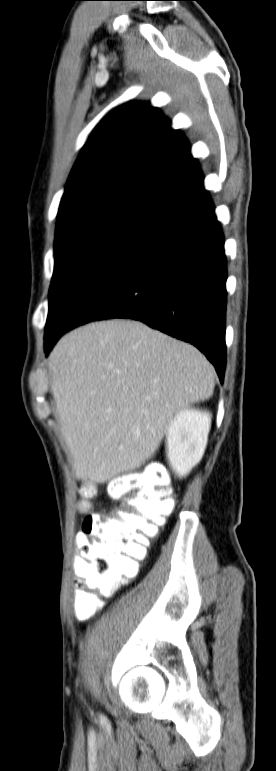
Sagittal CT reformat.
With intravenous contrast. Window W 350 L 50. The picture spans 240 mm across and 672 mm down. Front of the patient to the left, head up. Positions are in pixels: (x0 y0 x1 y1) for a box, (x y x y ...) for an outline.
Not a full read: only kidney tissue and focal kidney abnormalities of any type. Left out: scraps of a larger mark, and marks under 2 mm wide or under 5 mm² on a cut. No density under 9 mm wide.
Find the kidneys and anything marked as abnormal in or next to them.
The right renal parenchyma is at (164 408 212 479).